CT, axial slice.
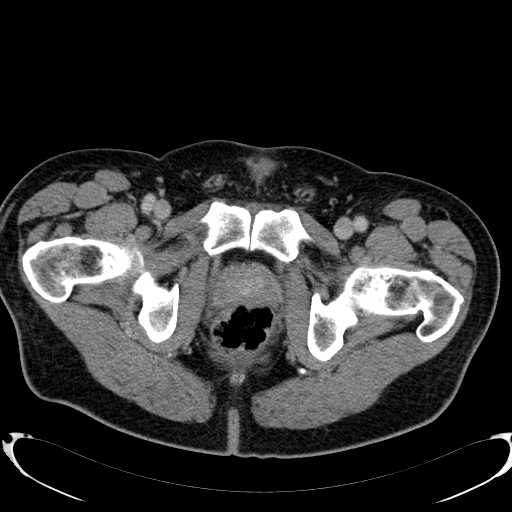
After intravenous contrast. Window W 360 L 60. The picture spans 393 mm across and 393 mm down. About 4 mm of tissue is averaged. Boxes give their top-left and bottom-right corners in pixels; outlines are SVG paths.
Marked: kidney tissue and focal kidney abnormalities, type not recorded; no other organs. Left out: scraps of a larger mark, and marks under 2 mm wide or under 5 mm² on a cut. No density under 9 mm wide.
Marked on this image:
This slice is roughly 19 cm below the level of the kidneys and shows no kidney.